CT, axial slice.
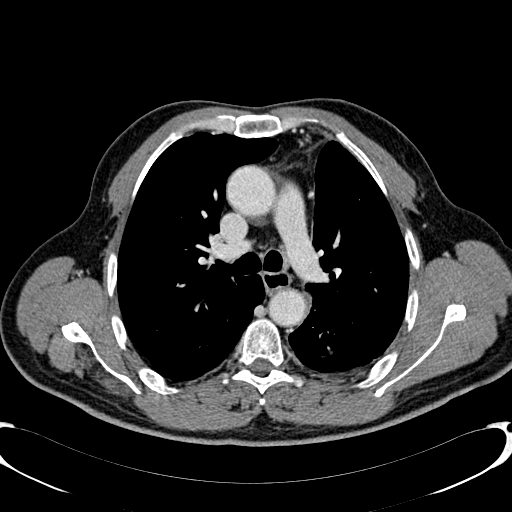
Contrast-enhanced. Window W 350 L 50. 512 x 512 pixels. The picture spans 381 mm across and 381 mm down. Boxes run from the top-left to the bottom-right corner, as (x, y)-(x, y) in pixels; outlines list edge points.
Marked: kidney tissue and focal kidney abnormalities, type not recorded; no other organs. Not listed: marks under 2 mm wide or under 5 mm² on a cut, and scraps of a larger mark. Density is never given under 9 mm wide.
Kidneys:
The slice lies above the level of the kidneys, by roughly 18 cm; no kidney tissue is cut.